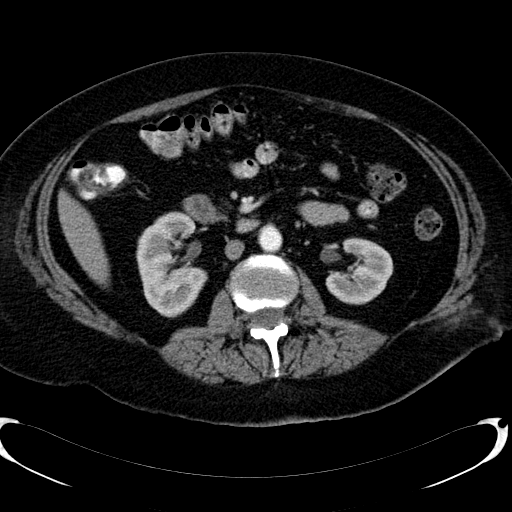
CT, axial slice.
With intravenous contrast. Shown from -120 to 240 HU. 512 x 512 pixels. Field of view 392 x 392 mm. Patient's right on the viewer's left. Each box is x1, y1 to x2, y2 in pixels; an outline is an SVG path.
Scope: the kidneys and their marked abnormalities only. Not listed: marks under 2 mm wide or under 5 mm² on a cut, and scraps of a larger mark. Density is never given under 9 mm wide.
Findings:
Right kidney tissue: x1=134 y1=210 x2=209 y2=319. The left renal parenchyma is at x1=324 y1=237 x2=395 y2=307; the slice crosses its mid portion.
No focal abnormality is marked in either kidney on this image.